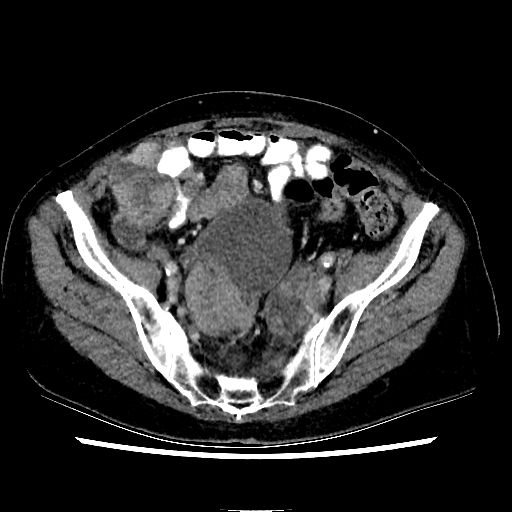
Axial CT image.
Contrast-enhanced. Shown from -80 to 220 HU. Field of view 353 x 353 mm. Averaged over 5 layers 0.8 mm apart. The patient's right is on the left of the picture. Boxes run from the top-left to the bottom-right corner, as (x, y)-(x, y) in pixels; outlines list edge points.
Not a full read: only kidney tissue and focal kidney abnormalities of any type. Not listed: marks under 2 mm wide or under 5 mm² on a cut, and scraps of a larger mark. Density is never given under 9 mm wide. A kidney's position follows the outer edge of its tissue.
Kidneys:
The slice lies below the level of the kidneys, by roughly 9 cm; no kidney tissue is cut.